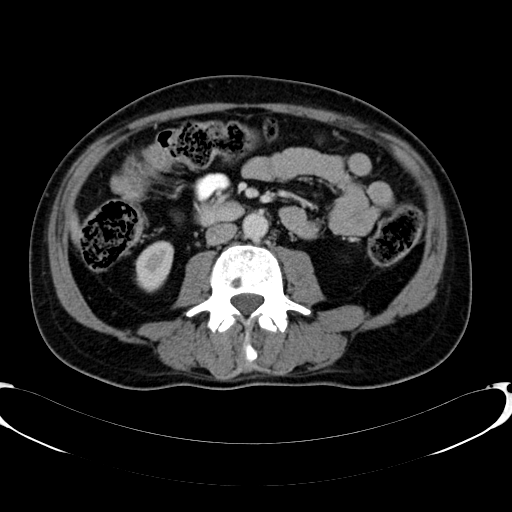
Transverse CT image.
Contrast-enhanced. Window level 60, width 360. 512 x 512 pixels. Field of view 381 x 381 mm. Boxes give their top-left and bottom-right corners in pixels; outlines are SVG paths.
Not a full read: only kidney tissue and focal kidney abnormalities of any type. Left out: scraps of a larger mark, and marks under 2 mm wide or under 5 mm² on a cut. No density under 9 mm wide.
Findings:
Right kidney tissue: outline M159 241L171 243L173 246L172 266L169 270L167 280L164 282V284L155 292H146L138 285L136 280V261L146 247Z, at the level of its lower third. The left kidney ends at about this level.
No focal abnormality is marked in the right kidney on this image.